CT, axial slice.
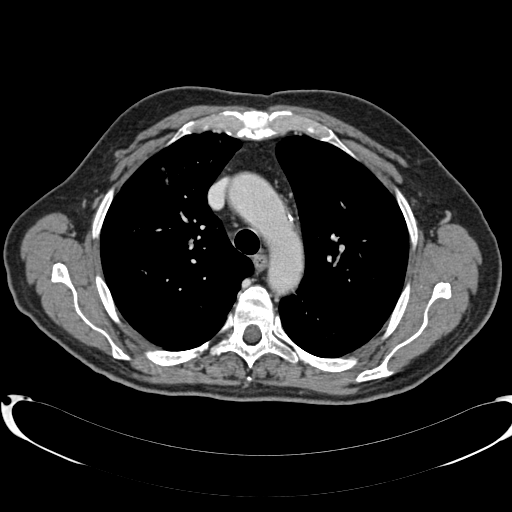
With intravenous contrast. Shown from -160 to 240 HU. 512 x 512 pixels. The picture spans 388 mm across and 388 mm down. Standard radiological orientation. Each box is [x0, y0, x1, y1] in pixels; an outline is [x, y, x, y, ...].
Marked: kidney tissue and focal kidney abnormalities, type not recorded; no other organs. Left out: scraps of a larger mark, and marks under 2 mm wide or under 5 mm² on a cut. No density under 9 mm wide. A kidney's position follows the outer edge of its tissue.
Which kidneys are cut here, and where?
The slice lies above the level of the kidneys, by about 22 cm; no kidney tissue is cut.
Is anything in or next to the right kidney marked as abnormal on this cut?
No.
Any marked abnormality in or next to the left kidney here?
No.